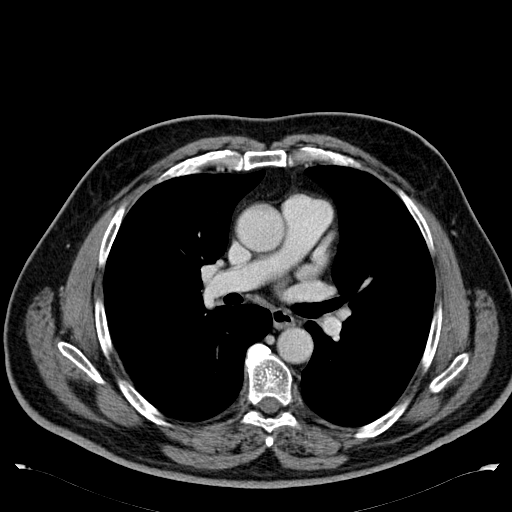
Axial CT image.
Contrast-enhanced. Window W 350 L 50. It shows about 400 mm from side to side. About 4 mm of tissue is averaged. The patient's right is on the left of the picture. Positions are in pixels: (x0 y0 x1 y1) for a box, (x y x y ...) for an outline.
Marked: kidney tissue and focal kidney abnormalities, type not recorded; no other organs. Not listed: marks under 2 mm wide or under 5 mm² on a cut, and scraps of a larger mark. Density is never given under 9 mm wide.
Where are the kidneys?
The slice lies above the level of the kidneys, by about 14 cm; no kidney tissue is cut.
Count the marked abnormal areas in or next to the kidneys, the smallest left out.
None.